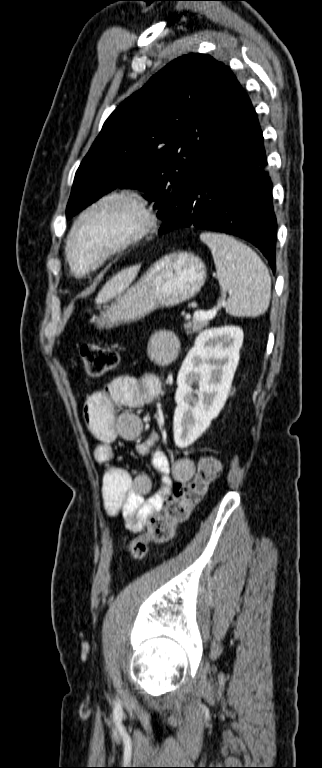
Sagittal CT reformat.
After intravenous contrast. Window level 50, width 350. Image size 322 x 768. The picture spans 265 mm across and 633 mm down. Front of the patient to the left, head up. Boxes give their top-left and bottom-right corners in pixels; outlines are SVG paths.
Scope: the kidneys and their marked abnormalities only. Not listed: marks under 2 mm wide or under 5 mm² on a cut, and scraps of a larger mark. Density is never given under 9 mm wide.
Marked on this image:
Left kidney tissue: outline M217 326H238L243 332V344L241 345L239 352V362L232 381V388L225 405L220 413L211 422L210 426L206 429L203 435H201L190 446L186 448H179L176 445L174 437V415L176 408L177 375L181 368L183 360L194 345L195 339L199 333H202L205 329L215 328Z.
The left kidney shows no marked lesion here.